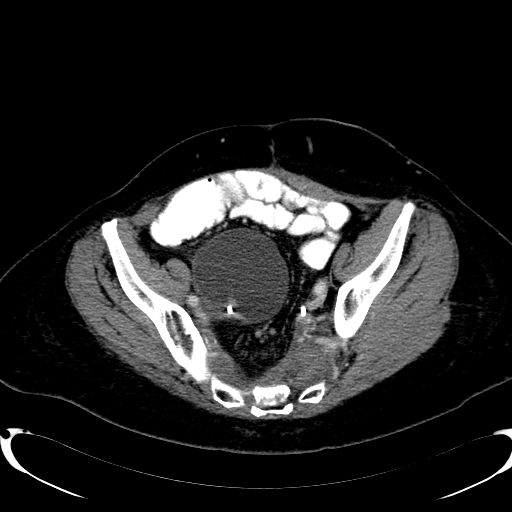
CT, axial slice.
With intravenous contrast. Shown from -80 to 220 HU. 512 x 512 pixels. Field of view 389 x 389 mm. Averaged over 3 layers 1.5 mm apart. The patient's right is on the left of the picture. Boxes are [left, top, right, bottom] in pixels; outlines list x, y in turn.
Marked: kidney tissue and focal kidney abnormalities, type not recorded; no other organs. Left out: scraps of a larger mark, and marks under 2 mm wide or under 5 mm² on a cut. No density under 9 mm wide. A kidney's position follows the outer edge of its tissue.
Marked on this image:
No kidney is on this slice, which lies about 12 cm below the level of the kidneys.